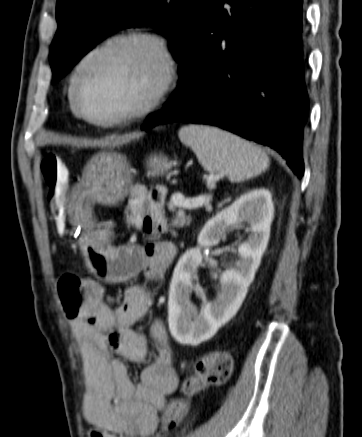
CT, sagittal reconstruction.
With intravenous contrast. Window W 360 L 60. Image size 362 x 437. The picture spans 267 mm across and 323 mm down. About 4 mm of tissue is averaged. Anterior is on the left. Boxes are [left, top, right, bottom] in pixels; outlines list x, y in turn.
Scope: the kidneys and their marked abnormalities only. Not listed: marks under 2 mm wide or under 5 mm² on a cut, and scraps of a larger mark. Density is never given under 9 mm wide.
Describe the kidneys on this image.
Left kidney tissue: outline [261, 188, 270, 190, 272, 194, 272, 198, 274, 201, 274, 218, 271, 223, 270, 237, 268, 239, 267, 247, 260, 261, 259, 267, 256, 271, 255, 278, 245, 296, 244, 301, 236, 315, 228, 323, 220, 328, 211, 339, 209, 339, 205, 343, 201, 343, 196, 347, 181, 345, 173, 338, 169, 329, 168, 321, 169, 287, 179, 259, 184, 252, 198, 244, 197, 240, 200, 230, 211, 217, 213, 217, 215, 214, 229, 205, 231, 205, 237, 198, 243, 194, 253, 189].